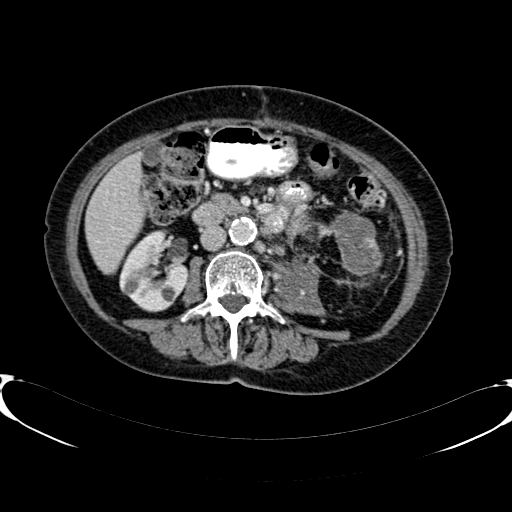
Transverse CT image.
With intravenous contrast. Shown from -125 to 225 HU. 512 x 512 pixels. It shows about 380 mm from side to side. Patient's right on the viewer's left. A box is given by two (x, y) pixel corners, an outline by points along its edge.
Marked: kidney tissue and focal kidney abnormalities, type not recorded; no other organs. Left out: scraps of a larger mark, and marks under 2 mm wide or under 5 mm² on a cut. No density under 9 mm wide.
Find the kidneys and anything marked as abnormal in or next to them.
Right kidney tissue: outline (154, 232) (164, 232) (166, 233) (166, 238) (164, 239) (163, 243) (163, 251) (156, 257) (156, 260) (152, 261) (148, 266) (148, 267) (152, 271) (156, 272) (152, 277) (152, 279) (156, 283) (162, 282) (166, 279) (171, 265) (174, 264) (181, 264) (187, 269) (187, 280) (185, 288) (174, 300) (173, 298) (175, 292) (171, 287) (168, 286) (162, 288) (162, 296) (165, 300) (171, 302) (171, 305) (164, 310) (141, 309) (136, 303) (129, 298) (128, 295) (133, 293) (138, 288) (138, 282) (134, 280) (129, 280) (126, 283) (124, 289) (120, 288) (119, 284) (121, 272) (123, 271) (125, 261) (127, 260) (129, 253) (144, 237), at the level of its mid portion. There is no left kidney.
[{"finding": "lesion", "kidney": "right", "site": "posterolateral part", "size": "13 mm", "density": "average density 30 HU, hypodense to the adjacent parenchyma (120 HU)", "location": "(122, 279)-(140, 296)"},
{"finding": "lesion", "kidney": "right", "site": "posteromedial part", "size": "12 mm", "density": "average density 5 HU, close to water in density, lower than the kidney tissue beside it (about 140 HU)", "location": "(160, 285)-(176, 303)"}]